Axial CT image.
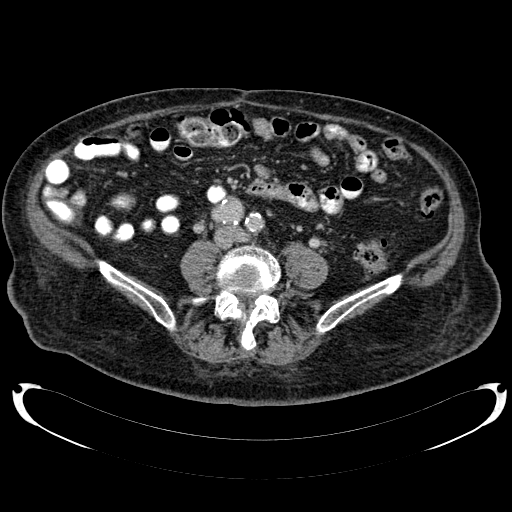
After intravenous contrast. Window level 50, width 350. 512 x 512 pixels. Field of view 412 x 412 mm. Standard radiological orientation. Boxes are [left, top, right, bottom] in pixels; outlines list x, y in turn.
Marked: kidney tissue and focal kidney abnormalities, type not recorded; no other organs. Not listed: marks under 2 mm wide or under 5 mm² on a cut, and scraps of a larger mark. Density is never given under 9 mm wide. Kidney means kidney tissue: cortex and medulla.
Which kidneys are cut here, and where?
This slice is less than 3 cm below the level of the kidneys and shows no kidney.
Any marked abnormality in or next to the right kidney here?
No.
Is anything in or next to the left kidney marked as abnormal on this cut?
No.